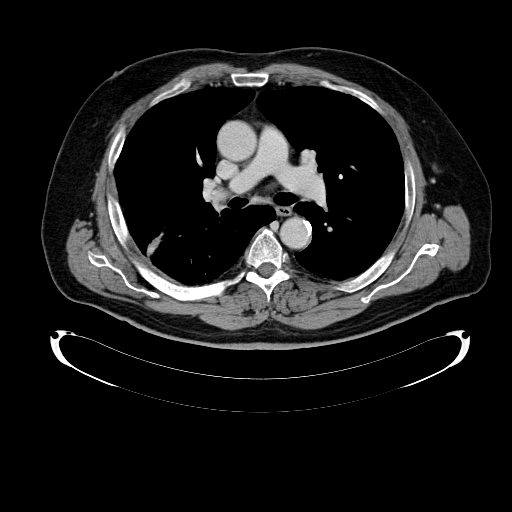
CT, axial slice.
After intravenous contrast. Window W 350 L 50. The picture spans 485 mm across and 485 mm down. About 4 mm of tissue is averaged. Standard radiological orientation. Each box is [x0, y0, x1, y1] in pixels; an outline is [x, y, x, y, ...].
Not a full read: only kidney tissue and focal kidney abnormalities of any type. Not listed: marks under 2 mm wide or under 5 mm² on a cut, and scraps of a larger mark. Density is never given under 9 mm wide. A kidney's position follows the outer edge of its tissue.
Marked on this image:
This slice is about 16 cm above the level of the kidneys and shows no kidney.